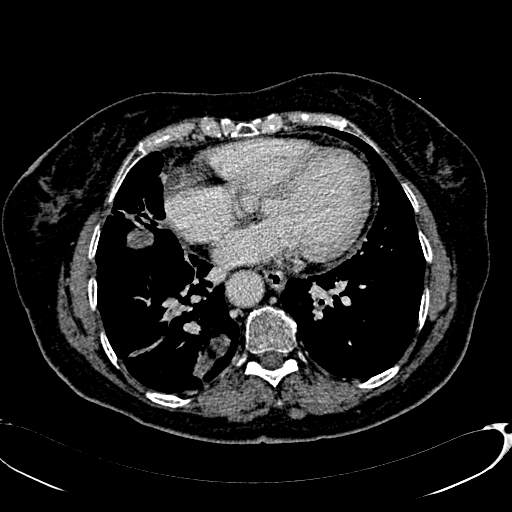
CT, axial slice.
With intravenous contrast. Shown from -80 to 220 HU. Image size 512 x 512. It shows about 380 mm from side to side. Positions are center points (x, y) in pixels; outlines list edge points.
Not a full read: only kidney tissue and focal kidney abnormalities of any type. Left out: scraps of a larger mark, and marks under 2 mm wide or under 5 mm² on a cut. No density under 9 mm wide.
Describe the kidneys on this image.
The slice lies above the level of the kidneys, by about 9 cm; no kidney tissue is cut.